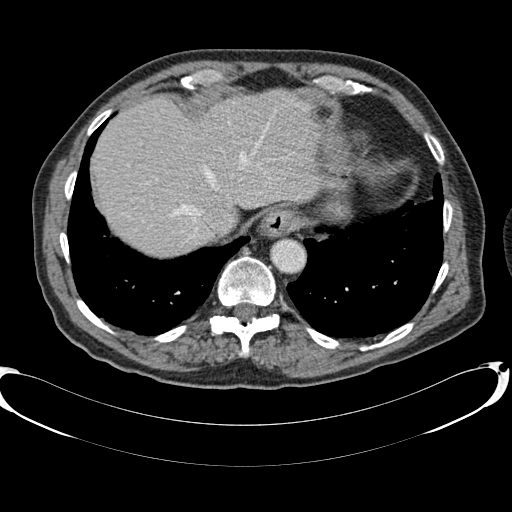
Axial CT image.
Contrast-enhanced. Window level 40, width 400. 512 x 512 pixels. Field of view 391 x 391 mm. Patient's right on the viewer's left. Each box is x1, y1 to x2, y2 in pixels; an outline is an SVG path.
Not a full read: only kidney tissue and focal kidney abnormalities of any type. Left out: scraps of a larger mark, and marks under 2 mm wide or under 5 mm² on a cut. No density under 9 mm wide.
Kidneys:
No kidney is on this slice, which lies roughly 4 cm above the level of the kidneys.